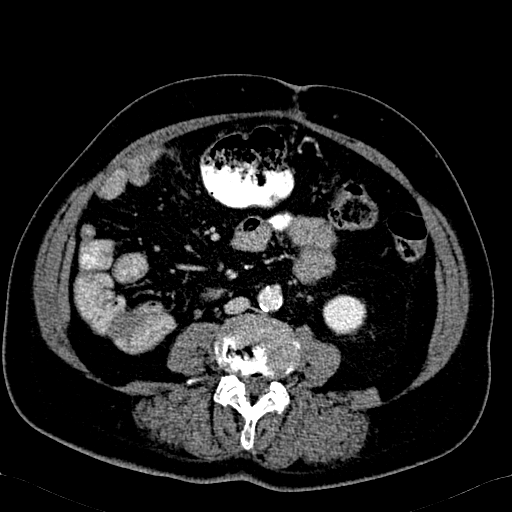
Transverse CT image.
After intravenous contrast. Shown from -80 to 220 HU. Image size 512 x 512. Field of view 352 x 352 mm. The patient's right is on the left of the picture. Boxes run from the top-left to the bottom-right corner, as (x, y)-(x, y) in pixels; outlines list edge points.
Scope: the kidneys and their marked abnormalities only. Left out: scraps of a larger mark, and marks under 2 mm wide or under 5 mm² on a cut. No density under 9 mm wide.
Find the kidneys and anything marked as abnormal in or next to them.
The right kidney is not seen on this cut. Left kidney tissue: (322, 293)-(368, 334), at the level of its lower third.
No focal lesion is recorded in the left kidney on this cut.